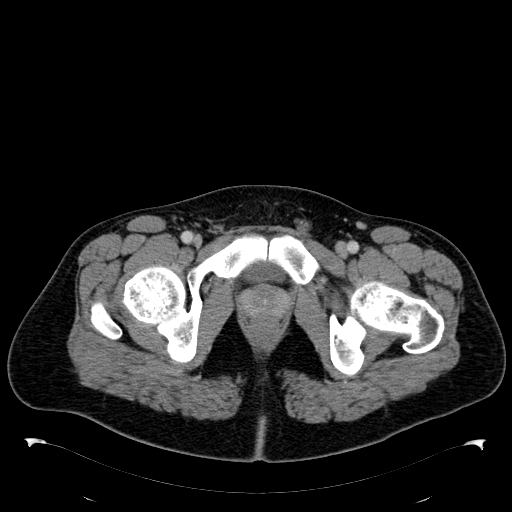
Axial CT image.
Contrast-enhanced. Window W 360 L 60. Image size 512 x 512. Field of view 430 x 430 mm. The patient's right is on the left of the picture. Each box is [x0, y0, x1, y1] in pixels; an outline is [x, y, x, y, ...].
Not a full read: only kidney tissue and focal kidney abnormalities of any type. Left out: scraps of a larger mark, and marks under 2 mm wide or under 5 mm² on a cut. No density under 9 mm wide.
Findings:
This slice is roughly 22 cm below the level of the kidneys and shows no kidney.